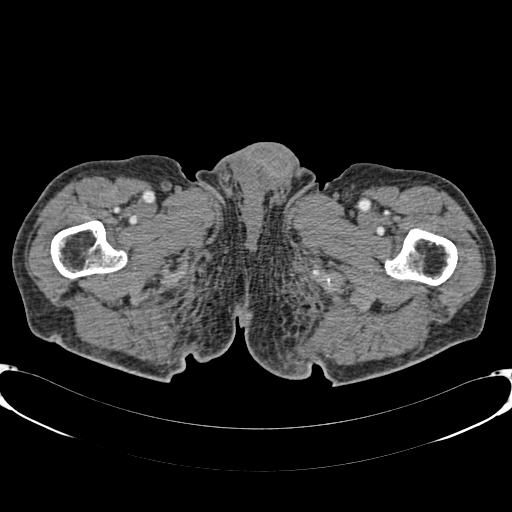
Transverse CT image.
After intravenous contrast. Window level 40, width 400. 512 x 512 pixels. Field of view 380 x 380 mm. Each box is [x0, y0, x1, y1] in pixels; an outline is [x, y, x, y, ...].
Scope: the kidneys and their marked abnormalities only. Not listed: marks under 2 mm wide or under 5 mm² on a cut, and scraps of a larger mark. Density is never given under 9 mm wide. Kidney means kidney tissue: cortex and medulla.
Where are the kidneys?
The slice lies below the level of the kidneys, by about 27 cm; no kidney tissue is cut.
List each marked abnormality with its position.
None.